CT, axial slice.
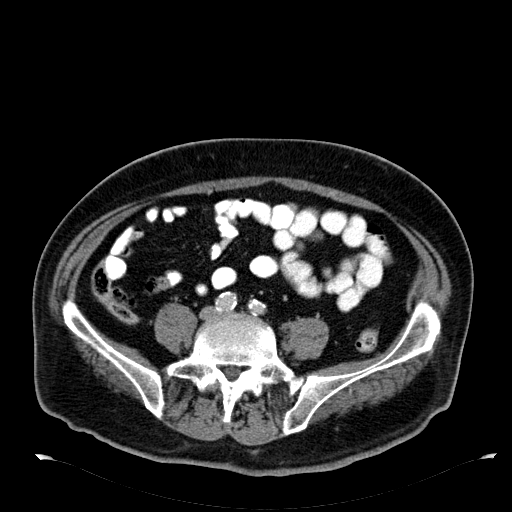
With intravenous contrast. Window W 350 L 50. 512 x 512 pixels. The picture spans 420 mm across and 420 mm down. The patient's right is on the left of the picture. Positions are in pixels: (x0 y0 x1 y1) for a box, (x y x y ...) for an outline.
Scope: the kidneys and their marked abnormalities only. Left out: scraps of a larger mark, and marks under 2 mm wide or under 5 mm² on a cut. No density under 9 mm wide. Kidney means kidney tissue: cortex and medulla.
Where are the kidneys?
The slice lies below the level of the kidneys, by roughly 7 cm; no kidney tissue is cut.
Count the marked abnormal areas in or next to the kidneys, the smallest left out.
None.